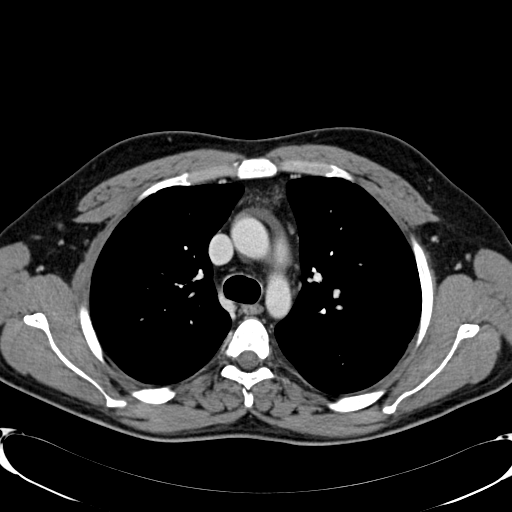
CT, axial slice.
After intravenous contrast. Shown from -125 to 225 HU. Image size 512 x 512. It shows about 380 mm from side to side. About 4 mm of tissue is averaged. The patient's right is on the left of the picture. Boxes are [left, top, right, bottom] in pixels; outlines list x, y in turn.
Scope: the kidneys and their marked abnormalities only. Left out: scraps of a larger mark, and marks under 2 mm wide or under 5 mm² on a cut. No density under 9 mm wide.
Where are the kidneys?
This slice is roughly 17 cm above the level of the kidneys and shows no kidney.
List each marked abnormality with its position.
None.